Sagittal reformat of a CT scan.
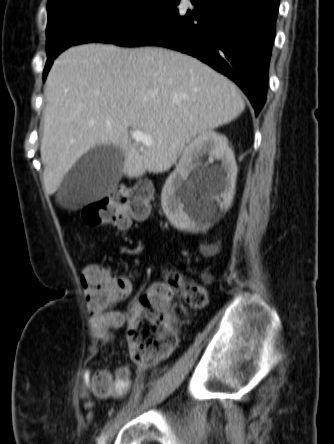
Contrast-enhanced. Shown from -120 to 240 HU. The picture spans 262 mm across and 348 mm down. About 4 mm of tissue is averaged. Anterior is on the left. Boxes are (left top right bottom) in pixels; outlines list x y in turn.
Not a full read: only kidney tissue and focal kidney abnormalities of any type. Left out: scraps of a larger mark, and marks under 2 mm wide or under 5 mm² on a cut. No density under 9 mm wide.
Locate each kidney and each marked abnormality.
Right kidney tissue: (160 130 240 233).
No focal abnormality is marked in the right kidney on this image.